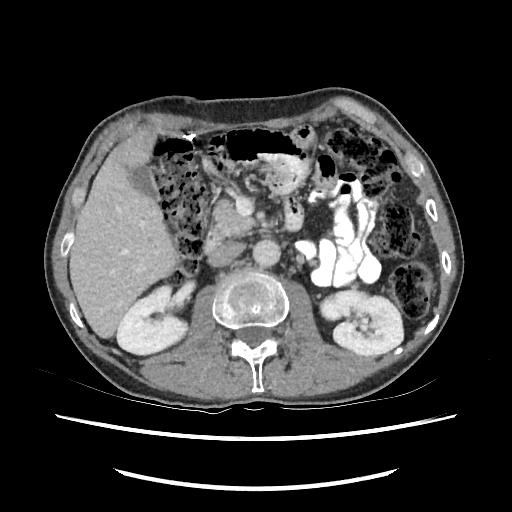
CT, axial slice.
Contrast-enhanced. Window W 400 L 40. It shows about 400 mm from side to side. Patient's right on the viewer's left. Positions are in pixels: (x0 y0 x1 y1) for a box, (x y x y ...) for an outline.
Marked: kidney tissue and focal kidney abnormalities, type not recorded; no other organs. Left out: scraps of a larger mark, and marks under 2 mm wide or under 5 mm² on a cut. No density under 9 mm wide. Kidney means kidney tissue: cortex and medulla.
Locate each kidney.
Right kidney tissue: outline (162 287 168 287 170 289 170 301 165 307 157 310 151 310 148 313 146 321 150 326 154 327 157 326 165 317 180 318 186 325 186 333 171 346 153 354 134 354 126 351 121 346 119 346 117 341 118 327 123 321 128 310 132 306); the slice crosses its mid portion. Left kidney tissue: outline (348 290 363 292 366 293 368 296 381 296 394 304 399 311 404 332 404 339 397 347 389 349 388 349 391 351 385 352 381 355 361 355 335 342 333 338 335 329 345 322 353 325 357 331 364 335 373 335 376 332 371 325 372 318 360 310 355 308 351 310 350 305 349 313 347 315 341 315 338 319 327 319 323 315 322 305 324 301 332 298 339 291).
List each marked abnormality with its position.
No focal lesion is recorded in either kidney on this cut.